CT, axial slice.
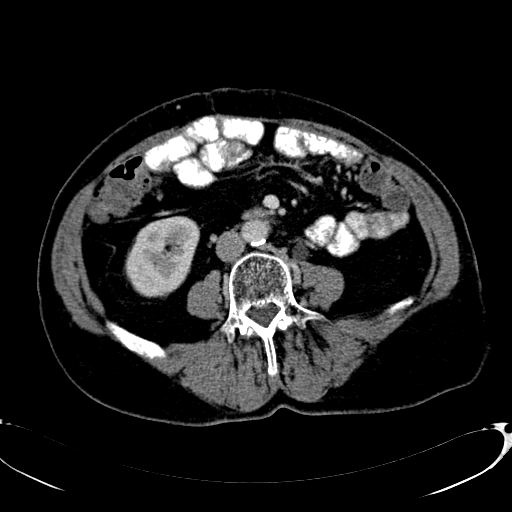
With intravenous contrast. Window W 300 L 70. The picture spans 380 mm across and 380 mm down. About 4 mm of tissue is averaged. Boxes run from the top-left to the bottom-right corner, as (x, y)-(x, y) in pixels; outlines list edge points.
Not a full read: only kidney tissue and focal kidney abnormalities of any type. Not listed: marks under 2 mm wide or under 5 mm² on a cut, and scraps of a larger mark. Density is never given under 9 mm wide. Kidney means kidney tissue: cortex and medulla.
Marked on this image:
Right kidney (124, 214)-(202, 299). No left kidney on this image.
No focal abnormality is marked in the right kidney on this image.